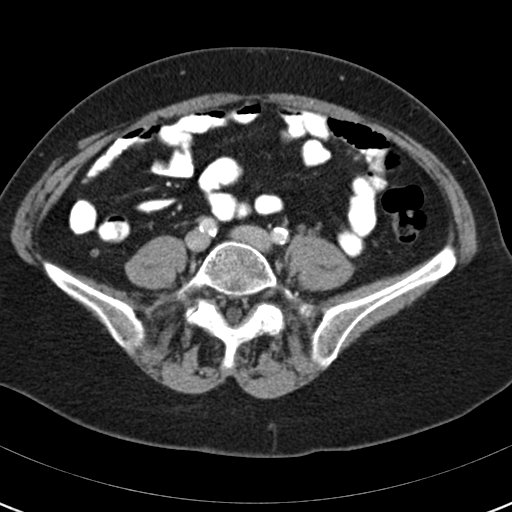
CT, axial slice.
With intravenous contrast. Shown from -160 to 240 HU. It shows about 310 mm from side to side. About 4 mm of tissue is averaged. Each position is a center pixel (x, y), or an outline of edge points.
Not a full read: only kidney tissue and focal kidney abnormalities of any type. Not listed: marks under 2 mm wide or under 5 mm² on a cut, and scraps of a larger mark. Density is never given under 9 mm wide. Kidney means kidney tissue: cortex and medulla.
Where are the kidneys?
The slice lies below the level of the kidneys, by roughly 7 cm; no kidney tissue is cut.
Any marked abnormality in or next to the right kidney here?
No.
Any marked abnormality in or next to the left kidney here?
No.